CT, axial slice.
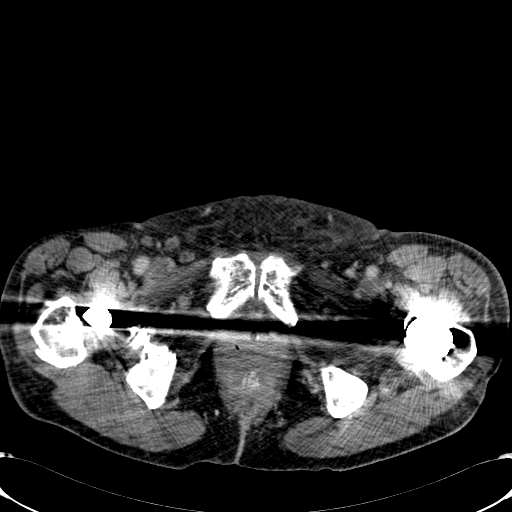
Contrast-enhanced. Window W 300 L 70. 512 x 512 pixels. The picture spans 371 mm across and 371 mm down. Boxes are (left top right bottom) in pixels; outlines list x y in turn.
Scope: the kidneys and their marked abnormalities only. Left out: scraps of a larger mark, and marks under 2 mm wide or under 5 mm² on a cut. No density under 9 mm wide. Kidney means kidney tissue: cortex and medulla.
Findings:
This slice is about 18 cm below the level of the kidneys and shows no kidney.